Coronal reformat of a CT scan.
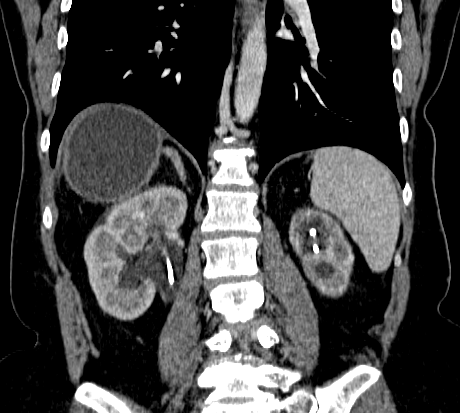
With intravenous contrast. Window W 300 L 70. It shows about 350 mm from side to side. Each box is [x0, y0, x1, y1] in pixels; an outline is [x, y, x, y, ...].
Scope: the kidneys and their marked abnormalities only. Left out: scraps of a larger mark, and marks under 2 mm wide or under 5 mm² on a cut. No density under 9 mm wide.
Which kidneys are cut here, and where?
Right kidney tissue: outline [151, 188, 177, 188, 181, 190, 187, 198, 187, 211, 184, 221, 181, 223, 181, 225, 176, 231, 171, 231, 167, 225, 155, 225, 153, 223, 146, 223, 144, 225, 144, 239, 140, 245, 140, 250, 135, 253, 127, 253, 125, 251, 122, 252, 122, 265, 125, 267, 120, 279, 122, 287, 135, 288, 140, 278, 150, 278, 154, 282, 155, 286, 155, 296, 145, 312, 141, 316, 133, 320, 121, 320, 119, 318, 114, 318, 106, 312, 97, 300, 93, 287, 90, 284, 88, 276, 88, 266, 84, 257, 84, 247, 93, 229, 101, 224, 104, 217, 116, 205, 128, 197, 132, 197]. Left kidney tissue: outline [303, 209, 316, 209, 318, 211, 322, 211, 334, 217, 342, 227, 344, 234, 352, 249, 354, 255, 354, 263, 351, 272, 351, 278, 345, 292, 338, 298, 330, 298, 322, 294, 319, 290, 317, 290, 316, 287, 306, 276, 304, 268, 293, 247, 293, 244, 289, 239, 289, 225, 292, 220, 292, 217].
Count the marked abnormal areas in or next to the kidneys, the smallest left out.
None.
No lesion is recorded in either kidney on this cut.